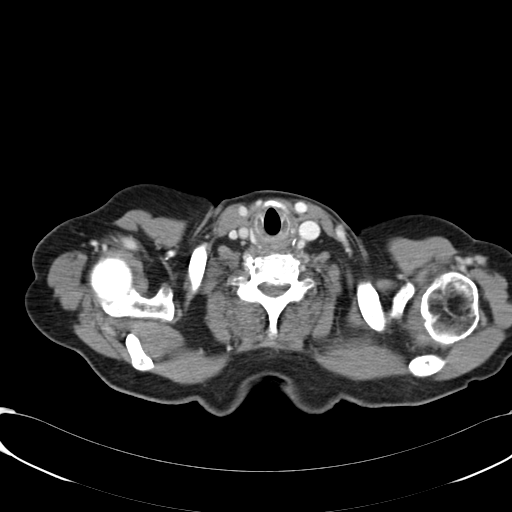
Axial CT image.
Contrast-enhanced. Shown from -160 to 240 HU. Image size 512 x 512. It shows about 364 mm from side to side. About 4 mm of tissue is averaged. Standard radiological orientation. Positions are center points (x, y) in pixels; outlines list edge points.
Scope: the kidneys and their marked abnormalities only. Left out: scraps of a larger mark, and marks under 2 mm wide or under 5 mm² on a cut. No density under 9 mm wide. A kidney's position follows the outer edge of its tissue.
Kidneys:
This slice is about 30 cm above the level of the kidneys and shows no kidney.